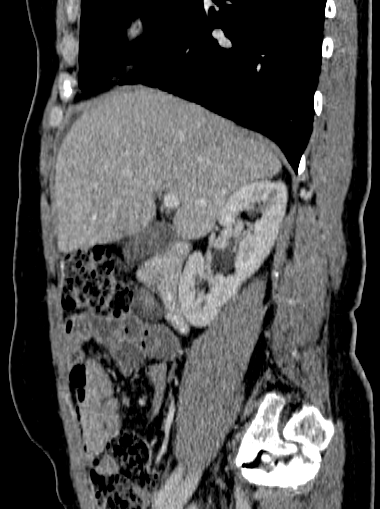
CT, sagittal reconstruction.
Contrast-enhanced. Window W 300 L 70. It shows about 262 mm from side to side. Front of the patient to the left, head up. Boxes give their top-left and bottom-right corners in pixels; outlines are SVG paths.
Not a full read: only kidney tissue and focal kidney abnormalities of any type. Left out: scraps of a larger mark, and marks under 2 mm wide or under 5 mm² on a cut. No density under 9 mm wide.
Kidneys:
Right kidney tissue: outline M257 181H271L273 183H283L288 192L287 202L284 208L285 215L282 217L279 231L270 249V252L262 263H260L248 276L240 280L236 288L237 293L233 294L229 300H226L224 301L226 304L218 308L216 314L217 317L204 326H197L195 324H192L187 319L184 313L179 296L181 276L186 267L188 259L195 252L201 253L208 260V269L205 271V273L210 274L212 276L221 274L224 277H225L236 272V261L238 258V250L240 247L239 241L242 236L237 233H233L232 228L230 226H223L220 223L223 215L222 212L229 203L233 194L240 189L248 185H251Z.
The right kidney shows no marked abnormality here.